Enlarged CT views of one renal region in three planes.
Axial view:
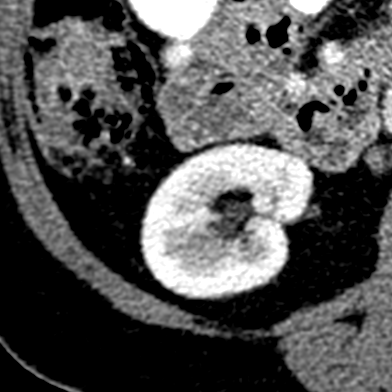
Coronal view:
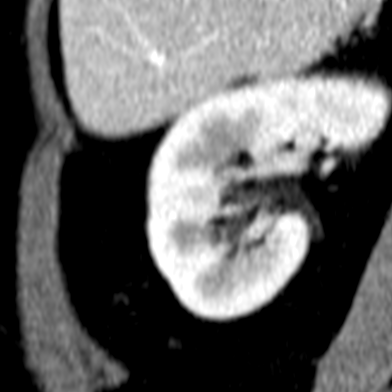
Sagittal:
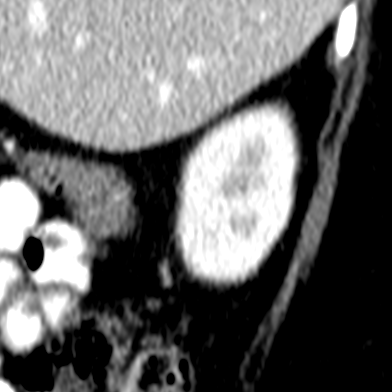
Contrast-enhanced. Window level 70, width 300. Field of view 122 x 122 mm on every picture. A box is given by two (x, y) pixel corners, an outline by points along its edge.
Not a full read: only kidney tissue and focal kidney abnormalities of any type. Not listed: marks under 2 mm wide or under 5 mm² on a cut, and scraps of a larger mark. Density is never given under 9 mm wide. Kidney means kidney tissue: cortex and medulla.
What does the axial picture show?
Right kidney (138, 140)-(317, 299).
The right kidney shows no marked focal lesion here.
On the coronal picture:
Right kidney tissue: (144, 72)-(391, 325).
The right kidney shows no marked focal lesion here.
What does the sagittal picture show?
Right kidney (174, 101)-(302, 286).
No focal lesion is recorded in the right kidney on this cut.